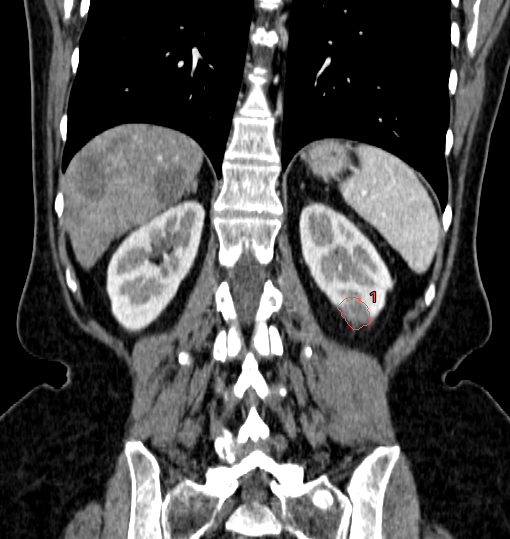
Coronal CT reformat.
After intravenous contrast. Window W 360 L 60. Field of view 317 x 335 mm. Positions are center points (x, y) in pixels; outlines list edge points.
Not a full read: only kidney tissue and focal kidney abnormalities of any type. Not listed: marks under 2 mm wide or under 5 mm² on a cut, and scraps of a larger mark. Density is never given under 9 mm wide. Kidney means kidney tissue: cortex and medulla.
Right kidney tissue: outline (181, 203) (200, 203) (205, 210) (205, 220) (201, 231) (201, 239) (192, 266) (184, 277) (174, 298) (169, 301) (169, 303) (153, 321) (147, 324) (145, 328) (126, 328) (123, 324) (119, 323) (115, 318) (113, 314) (109, 293) (107, 290) (108, 266) (110, 264) (110, 259) (121, 243) (130, 234) (132, 234) (148, 222) (151, 222) (163, 213) (167, 212) (172, 208) (176, 208). Left kidney tissue: outline (311, 203) (323, 203) (329, 208) (341, 213) (369, 240) (369, 242) (375, 249) (379, 257) (383, 261) (389, 273) (389, 277) (393, 282) (393, 289) (386, 294) (384, 298) (385, 303) (373, 321) (370, 321) (368, 318) (368, 313) (366, 311) (365, 306) (361, 304) (358, 300) (346, 300) (339, 307) (333, 304) (328, 296) (320, 289) (319, 285) (316, 282) (309, 267) (304, 260) (303, 245) (300, 234) (301, 217) (305, 208).
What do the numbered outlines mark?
1. 21 mm focal abnormality of the left kidney, mean about 70 HU, lower than the kidney tissue beside it (about 175 HU).